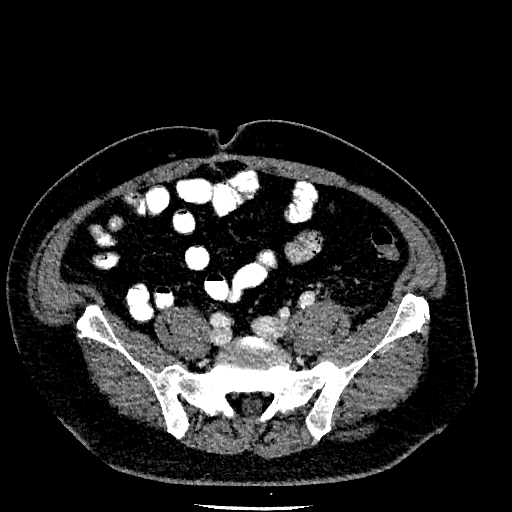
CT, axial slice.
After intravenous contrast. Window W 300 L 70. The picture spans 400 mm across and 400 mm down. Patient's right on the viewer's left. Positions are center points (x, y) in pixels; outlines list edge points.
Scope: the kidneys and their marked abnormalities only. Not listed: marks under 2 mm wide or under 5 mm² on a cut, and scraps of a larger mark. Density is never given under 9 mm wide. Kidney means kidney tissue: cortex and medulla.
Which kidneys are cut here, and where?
The slice lies below the level of the kidney, by roughly 5 cm; no kidney tissue is cut.
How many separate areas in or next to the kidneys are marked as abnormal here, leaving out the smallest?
None.